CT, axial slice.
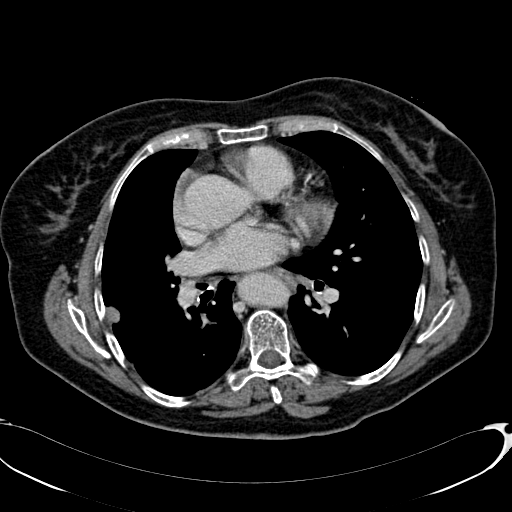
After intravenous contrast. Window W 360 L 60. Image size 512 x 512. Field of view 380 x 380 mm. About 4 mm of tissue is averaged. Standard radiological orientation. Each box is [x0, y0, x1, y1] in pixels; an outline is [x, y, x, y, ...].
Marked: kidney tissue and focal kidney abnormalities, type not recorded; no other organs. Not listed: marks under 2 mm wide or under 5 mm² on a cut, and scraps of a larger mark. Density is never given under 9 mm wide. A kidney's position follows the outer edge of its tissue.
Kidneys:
The slice lies above the level of the kidneys, by about 13 cm; no kidney tissue is cut.